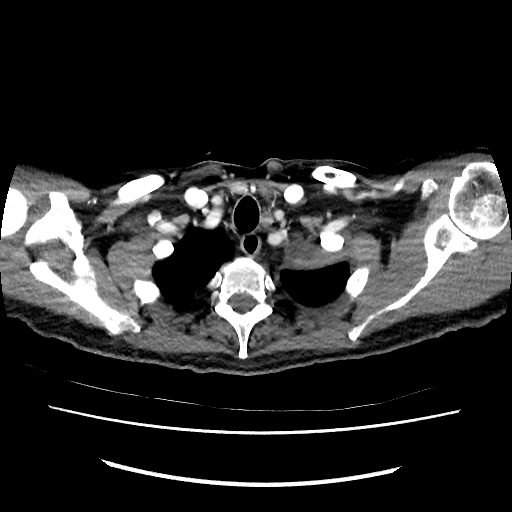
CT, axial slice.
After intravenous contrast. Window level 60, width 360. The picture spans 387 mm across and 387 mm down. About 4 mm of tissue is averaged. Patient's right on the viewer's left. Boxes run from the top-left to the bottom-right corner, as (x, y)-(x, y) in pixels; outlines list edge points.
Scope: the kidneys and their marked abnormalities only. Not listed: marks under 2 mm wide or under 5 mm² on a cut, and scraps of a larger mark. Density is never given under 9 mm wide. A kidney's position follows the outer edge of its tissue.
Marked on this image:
The slice lies above the level of the kidney, by about 26 cm; no kidney tissue is cut.